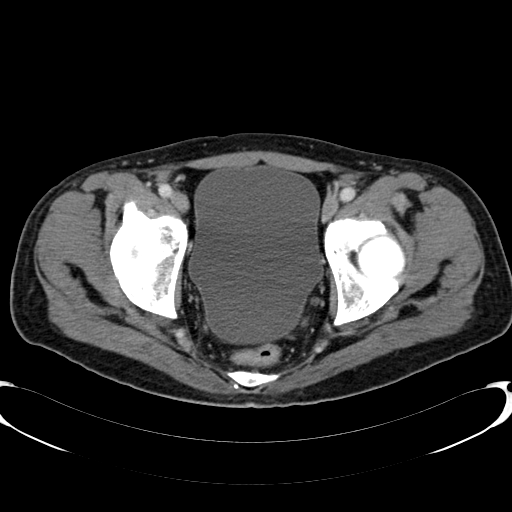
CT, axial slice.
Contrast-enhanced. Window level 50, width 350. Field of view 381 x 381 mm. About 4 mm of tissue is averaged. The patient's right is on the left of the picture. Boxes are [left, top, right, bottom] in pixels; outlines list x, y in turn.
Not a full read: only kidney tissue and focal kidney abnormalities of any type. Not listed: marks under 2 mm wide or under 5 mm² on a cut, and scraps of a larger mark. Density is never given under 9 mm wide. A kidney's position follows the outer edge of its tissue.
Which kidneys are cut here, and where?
The slice lies below the level of the kidneys, by about 17 cm; no kidney tissue is cut.
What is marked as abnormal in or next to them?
None.